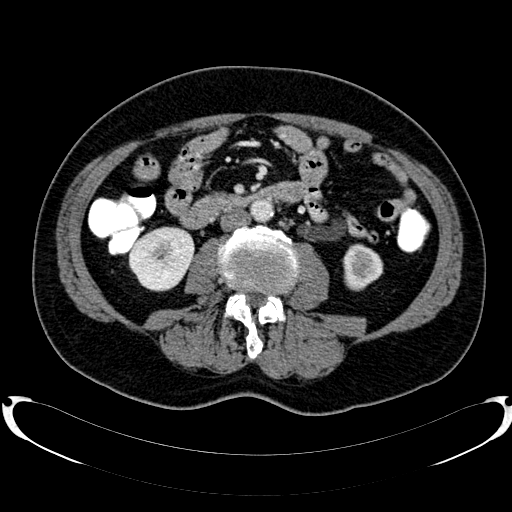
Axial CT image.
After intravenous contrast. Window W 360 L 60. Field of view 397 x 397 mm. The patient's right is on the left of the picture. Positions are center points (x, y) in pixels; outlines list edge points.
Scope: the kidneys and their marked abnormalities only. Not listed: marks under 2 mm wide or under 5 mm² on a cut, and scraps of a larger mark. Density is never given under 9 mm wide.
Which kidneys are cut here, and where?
Right kidney tissue: outline (164, 227) (174, 227) (182, 229) (188, 234) (190, 234) (194, 244) (194, 253) (190, 266) (188, 267) (187, 271) (184, 273) (182, 279) (179, 281) (177, 285) (169, 290) (152, 290) (142, 284) (137, 274) (130, 267) (129, 255) (133, 250) (136, 242) (138, 242) (138, 240) (143, 237) (142, 236), cut through its lower pole. Left kidney tissue: outline (355, 244) (362, 244) (365, 245) (367, 248) (370, 248) (379, 255) (383, 262) (382, 276) (379, 279) (372, 282) (365, 289) (359, 291) (348, 289) (347, 286) (344, 284) (343, 277) (344, 255) (346, 254) (350, 246), at the level of its lower pole.
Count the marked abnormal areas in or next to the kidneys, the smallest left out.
None.
No focal abnormality is marked in either kidney on this image.